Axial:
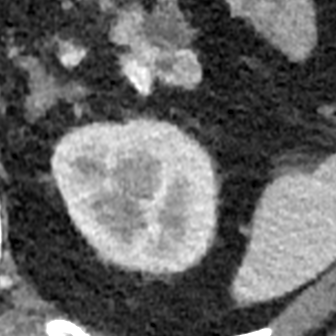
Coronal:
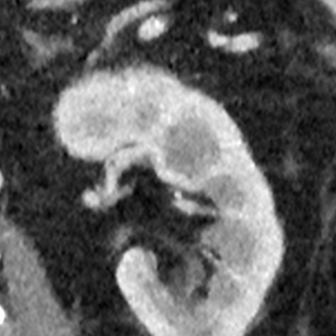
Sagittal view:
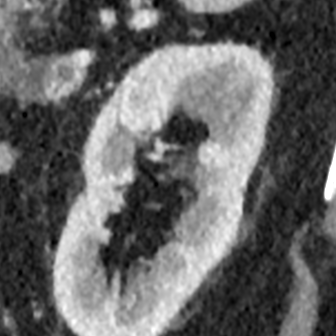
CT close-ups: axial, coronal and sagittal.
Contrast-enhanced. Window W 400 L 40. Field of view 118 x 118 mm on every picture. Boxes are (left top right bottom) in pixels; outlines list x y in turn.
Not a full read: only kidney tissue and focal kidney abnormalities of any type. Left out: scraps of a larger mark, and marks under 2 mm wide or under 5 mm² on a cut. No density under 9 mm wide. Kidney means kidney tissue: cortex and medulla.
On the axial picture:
Left kidney tissue: outline (130 121 159 122 172 125 184 134 188 134 197 145 201 145 204 152 210 156 213 165 213 170 215 172 215 220 211 243 207 251 192 265 176 274 151 274 149 272 142 272 135 268 123 267 111 263 105 257 101 256 97 249 88 242 86 237 81 234 77 226 73 224 70 219 65 198 61 195 56 178 53 175 53 150 56 148 62 136 89 124 121 124); the slice crosses its upper third.
No lesion is recorded in the left kidney on this cut.
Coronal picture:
Left kidney tissue: outline (130 68 158 70 178 79 184 85 202 92 219 103 230 115 239 129 255 163 263 172 266 185 272 193 274 212 279 220 282 231 283 255 280 269 276 273 270 289 264 296 259 314 254 319 246 335 150 335 131 313 128 304 123 298 117 281 117 269 120 258 124 252 129 249 138 248 148 252 157 262 159 276 163 282 180 287 196 297 205 296 208 293 213 274 218 268 220 261 219 252 204 238 204 233 218 219 218 208 206 194 192 192 183 188 171 187 159 177 158 173 151 166 144 150 136 144 125 145 105 159 85 160 70 156 58 141 57 135 54 131 54 109 57 106 63 91 82 77 95 74 115 75).
No focal abnormality is marked in the left kidney on this image.
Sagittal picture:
Left kidney tissue: outline (224 42 232 42 252 48 271 66 274 74 274 99 265 127 263 149 245 188 243 197 243 219 238 228 238 233 233 246 185 303 172 324 161 335 75 335 65 325 54 305 51 273 54 264 54 255 60 244 63 227 69 217 73 203 83 188 83 150 89 139 96 116 111 99 123 79 135 66 153 52 167 45 198 45).
No lesion is recorded in the left kidney on this cut.